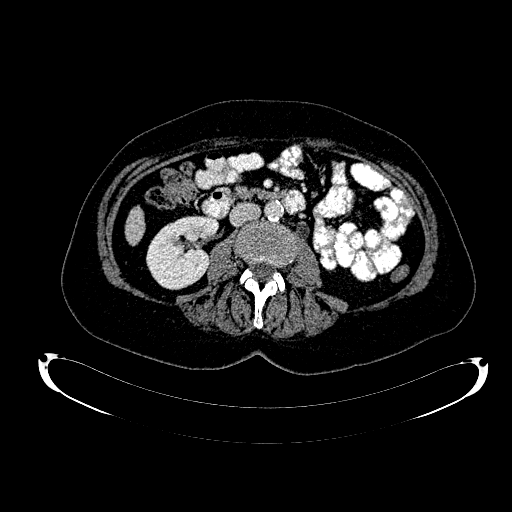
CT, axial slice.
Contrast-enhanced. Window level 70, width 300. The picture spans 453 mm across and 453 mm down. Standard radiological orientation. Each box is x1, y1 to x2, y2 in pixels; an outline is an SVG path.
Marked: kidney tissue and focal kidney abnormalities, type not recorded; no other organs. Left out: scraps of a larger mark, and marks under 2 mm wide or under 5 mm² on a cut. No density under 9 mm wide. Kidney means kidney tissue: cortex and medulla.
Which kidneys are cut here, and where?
The right renal parenchyma is at x1=144 y1=215 x2=221 y2=292, cut through its interpolar region. No left kidney on this image.
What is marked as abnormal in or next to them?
No abnormality is recorded in the right kidney on this cut.